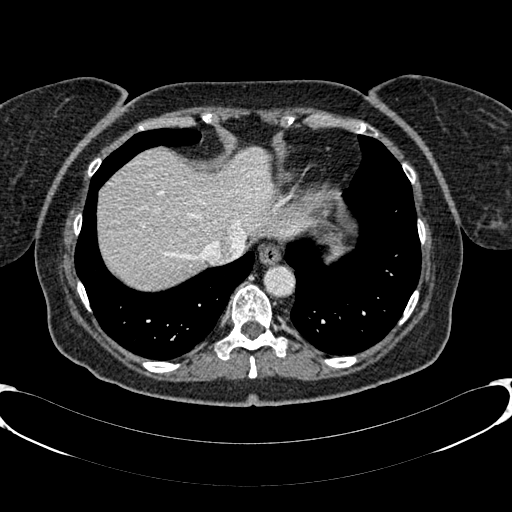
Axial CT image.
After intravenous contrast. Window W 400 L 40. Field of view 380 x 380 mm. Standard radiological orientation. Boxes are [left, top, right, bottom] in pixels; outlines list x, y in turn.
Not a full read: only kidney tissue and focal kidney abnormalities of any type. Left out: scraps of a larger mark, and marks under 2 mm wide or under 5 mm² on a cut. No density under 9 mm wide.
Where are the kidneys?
The slice lies above the level of the kidney, by roughly 6 cm; no kidney tissue is cut.
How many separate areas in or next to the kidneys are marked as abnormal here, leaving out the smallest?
None.